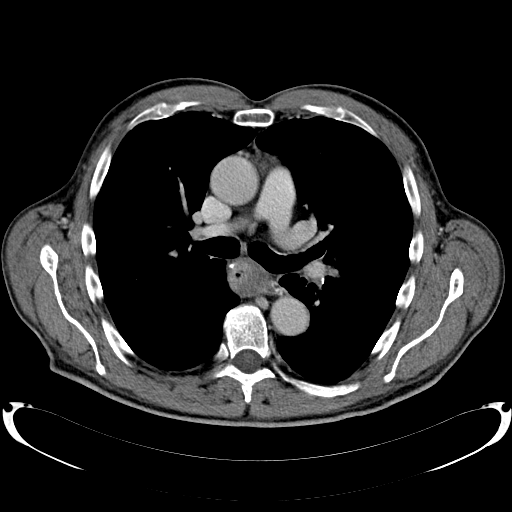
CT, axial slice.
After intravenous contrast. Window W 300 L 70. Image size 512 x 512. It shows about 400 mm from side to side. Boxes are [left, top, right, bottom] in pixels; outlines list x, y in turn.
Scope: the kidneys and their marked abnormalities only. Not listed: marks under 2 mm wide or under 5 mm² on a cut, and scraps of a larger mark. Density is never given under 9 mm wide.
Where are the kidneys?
No kidney is on this slice, which lies roughly 10 cm above the level of the kidneys.
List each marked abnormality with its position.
None.